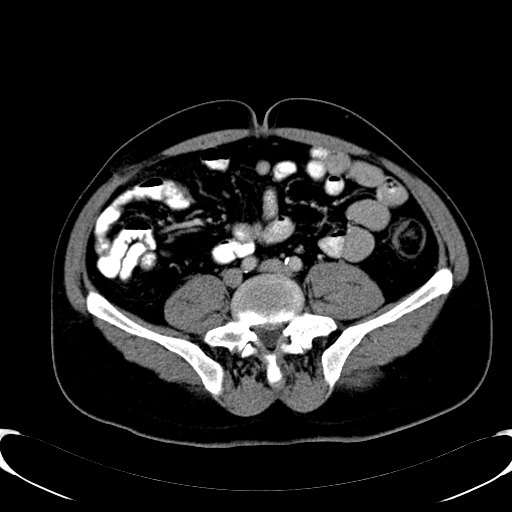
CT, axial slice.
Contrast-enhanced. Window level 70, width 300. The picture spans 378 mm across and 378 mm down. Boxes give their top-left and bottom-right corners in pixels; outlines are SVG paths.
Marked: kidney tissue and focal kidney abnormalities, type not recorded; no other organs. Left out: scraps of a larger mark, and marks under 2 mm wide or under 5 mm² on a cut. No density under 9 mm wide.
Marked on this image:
No kidney is on this slice, which lies less than 3 cm below the level of the kidney.